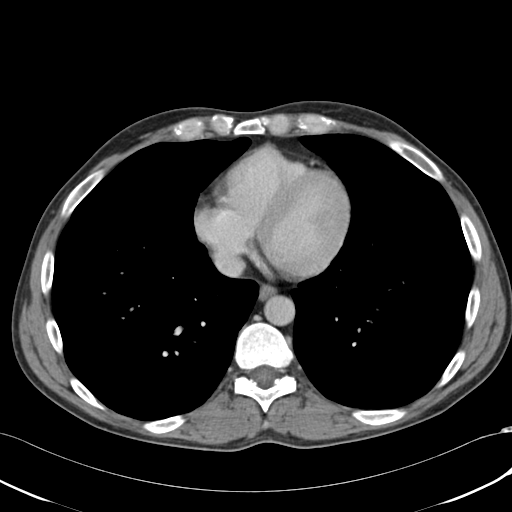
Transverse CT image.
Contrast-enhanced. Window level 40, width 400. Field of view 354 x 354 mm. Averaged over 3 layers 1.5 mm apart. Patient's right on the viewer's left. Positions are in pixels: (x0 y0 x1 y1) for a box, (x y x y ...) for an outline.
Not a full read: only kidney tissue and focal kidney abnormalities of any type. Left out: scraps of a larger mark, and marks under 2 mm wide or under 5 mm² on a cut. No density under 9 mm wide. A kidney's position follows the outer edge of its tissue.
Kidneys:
This slice is roughly 9 cm above the level of the kidneys and shows no kidney.